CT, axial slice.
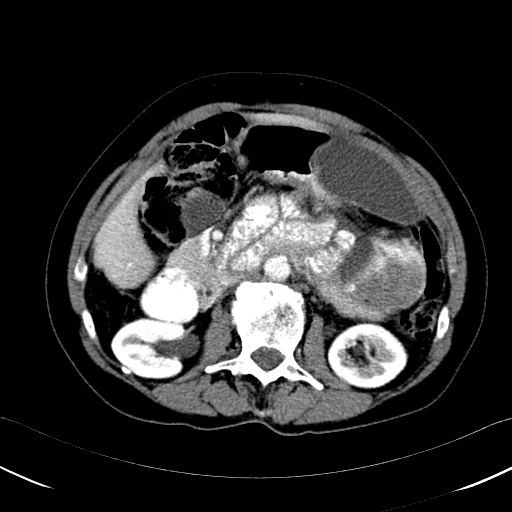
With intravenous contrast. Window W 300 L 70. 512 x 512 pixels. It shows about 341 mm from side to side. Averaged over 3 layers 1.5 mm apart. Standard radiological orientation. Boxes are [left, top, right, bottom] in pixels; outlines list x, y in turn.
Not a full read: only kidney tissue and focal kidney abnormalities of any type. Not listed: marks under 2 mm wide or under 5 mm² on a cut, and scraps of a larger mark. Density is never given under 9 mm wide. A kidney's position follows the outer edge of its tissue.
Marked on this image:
Right kidney tissue: outline [141, 319, 177, 324, 182, 327, 183, 335, 179, 340, 162, 342, 160, 341, 154, 343, 151, 346, 155, 354, 159, 357, 180, 359, 182, 363, 182, 369, 179, 373, 169, 377, 160, 378, 140, 377, 140, 375, 137, 375, 130, 368, 126, 367, 115, 356, 115, 354, 111, 350, 111, 342, 113, 338, 114, 339, 116, 335, 125, 327]; the slice crosses its middle third. Left kidney tissue: outline [357, 324, 375, 324, 379, 325, 380, 327, 383, 327, 388, 332, 392, 333, 401, 342, 402, 346, 404, 347, 405, 353, 407, 354, 407, 362, 405, 363, 405, 366, 402, 369, 402, 371, 389, 383, 384, 384, 383, 386, 354, 386, 353, 384, 348, 383, 340, 375, 336, 374, 335, 370, 332, 368, 328, 361, 328, 350, 332, 347, 333, 342, 345, 330, 350, 329, 351, 327, 356, 326].
No focal abnormality is marked in either kidney on this image.